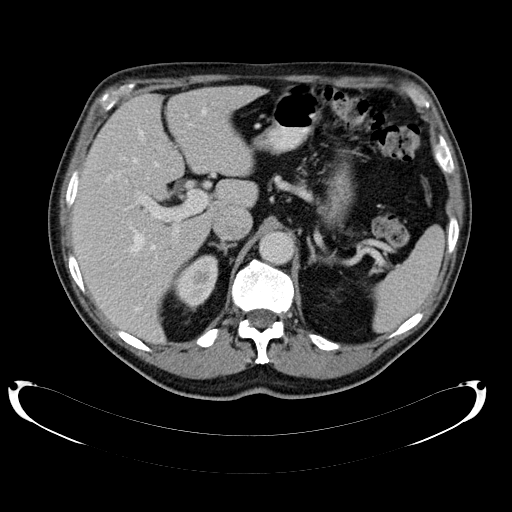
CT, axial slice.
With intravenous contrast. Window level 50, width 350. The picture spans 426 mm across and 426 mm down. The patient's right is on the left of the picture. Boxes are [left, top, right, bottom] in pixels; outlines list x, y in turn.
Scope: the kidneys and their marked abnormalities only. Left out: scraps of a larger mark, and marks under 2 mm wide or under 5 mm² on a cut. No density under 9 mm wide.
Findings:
Right kidney tissue: outline [205, 255, 211, 255, 218, 260, 216, 283, 207, 300, 203, 304, 192, 306, 178, 297, 176, 292, 177, 280, 180, 274, 190, 264], cut through its upper pole. No left kidney on this image.
No focal abnormality is marked in the right kidney on this image.